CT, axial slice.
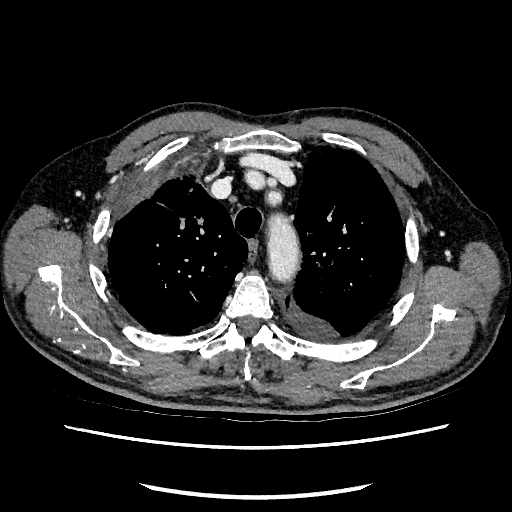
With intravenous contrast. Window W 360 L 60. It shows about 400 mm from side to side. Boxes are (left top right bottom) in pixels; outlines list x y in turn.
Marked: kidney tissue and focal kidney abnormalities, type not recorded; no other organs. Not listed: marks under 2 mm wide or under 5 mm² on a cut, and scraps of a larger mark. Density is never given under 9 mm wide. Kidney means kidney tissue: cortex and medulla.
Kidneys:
No kidney is on this slice, which lies roughly 19 cm above the level of the kidneys.